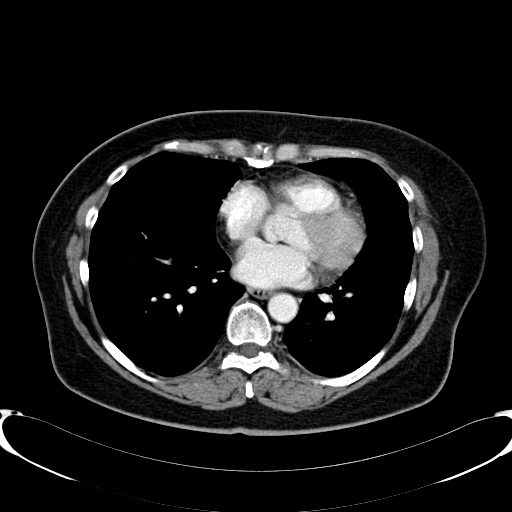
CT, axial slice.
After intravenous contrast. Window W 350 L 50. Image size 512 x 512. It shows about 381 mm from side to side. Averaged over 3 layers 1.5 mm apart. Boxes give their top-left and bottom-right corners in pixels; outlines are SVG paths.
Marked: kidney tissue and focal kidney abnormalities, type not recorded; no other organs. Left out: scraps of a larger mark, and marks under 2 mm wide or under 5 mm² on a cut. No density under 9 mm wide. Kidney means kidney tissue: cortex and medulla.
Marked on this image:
No kidney is on this slice, which lies about 11 cm above the level of the kidneys.